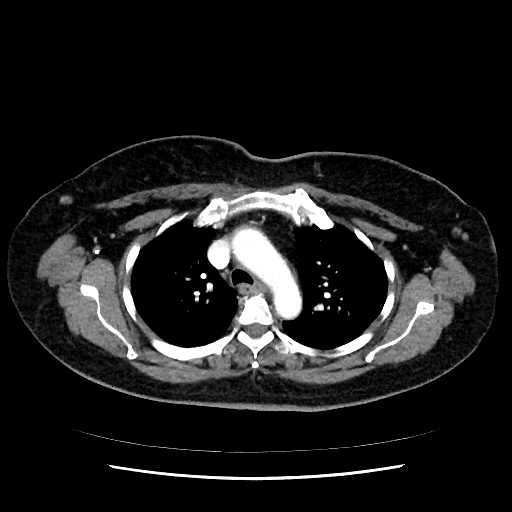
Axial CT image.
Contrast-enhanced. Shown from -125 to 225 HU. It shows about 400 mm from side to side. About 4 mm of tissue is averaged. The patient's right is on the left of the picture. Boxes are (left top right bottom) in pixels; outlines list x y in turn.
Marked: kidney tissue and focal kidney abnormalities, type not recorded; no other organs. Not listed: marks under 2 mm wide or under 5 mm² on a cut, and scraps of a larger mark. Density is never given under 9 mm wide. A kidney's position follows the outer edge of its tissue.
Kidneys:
No kidney is on this slice, which lies about 16 cm above the level of the kidneys.